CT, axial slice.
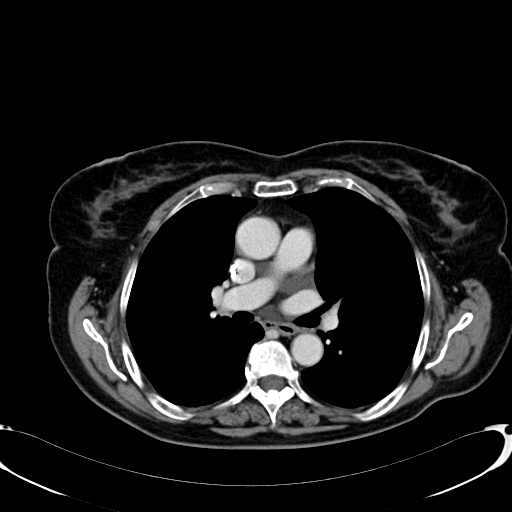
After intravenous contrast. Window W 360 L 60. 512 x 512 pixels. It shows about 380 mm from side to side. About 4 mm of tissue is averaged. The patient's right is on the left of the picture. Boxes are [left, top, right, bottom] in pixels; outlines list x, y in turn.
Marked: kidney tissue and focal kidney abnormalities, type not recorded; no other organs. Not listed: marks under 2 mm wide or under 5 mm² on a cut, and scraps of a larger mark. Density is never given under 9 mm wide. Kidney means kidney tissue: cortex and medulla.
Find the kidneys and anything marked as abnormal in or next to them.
The slice lies above the level of the kidneys, by roughly 14 cm; no kidney tissue is cut.